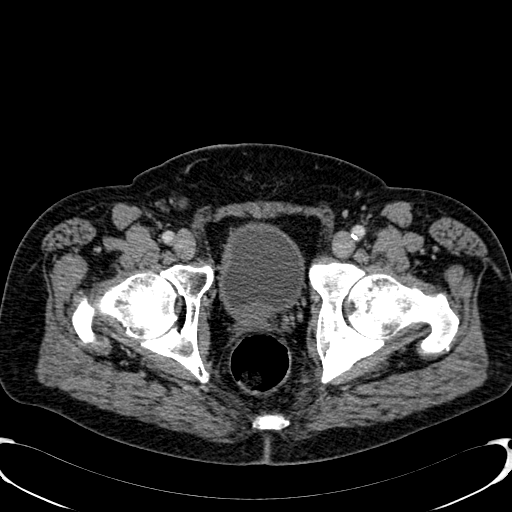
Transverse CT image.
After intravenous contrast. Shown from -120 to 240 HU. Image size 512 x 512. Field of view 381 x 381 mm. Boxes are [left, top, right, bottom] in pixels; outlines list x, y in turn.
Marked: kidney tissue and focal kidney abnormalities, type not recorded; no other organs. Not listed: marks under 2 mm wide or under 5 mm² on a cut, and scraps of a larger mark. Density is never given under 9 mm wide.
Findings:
The slice lies below the level of the kidneys, by about 18 cm; no kidney tissue is cut.